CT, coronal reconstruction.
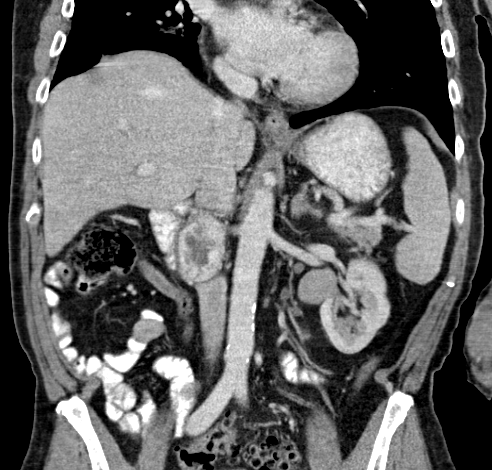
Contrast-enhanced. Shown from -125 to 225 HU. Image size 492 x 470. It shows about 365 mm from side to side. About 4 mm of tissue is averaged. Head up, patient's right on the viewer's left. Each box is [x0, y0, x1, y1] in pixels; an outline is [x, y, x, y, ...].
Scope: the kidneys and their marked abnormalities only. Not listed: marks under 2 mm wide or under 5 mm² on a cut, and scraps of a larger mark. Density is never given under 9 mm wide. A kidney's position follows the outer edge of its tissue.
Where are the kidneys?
Right kidney tissue: outline [198, 212, 208, 212, 212, 214, 222, 225, 226, 235, 227, 245, 218, 273, 209, 280, 199, 281, 190, 285, 180, 272, 177, 259, 177, 251, 180, 243, 182, 227, 193, 222, 195, 220, 194, 215], as outlined; it is close to the midline and possibly not kidney. Left kidney tissue: outline [356, 259, 365, 259, 370, 261, 384, 277, 386, 285, 386, 295, 390, 304, 390, 313, 387, 321, 372, 339, 371, 342, 361, 351, 354, 355, 345, 355, 338, 351, 325, 333, 321, 322, 320, 309, 325, 302, 333, 299, 336, 301, 337, 314, 340, 317, 349, 322, 353, 322, 359, 319, 359, 313, 363, 307, 362, 305, 346, 285, 346, 276, 349, 267, 351, 263].
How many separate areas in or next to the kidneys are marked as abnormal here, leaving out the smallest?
None.
No focal lesion is recorded in either kidney on this cut.